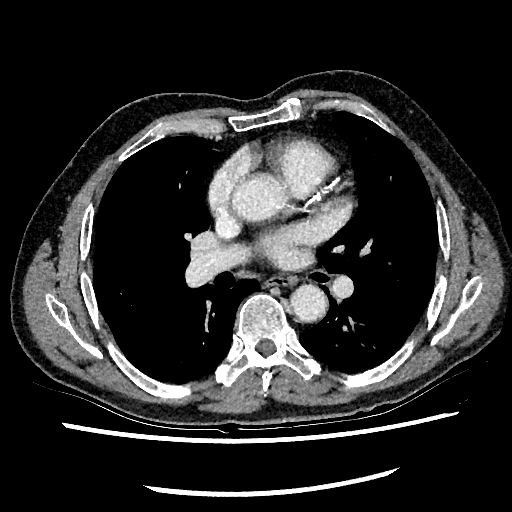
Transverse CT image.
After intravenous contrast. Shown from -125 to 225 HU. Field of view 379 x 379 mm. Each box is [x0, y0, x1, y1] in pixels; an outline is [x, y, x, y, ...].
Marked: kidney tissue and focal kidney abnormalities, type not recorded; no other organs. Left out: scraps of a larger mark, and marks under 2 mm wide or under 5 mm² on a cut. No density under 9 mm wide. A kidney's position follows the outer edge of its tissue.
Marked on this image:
The slice lies above the level of the kidneys, by roughly 15 cm; no kidney tissue is cut.